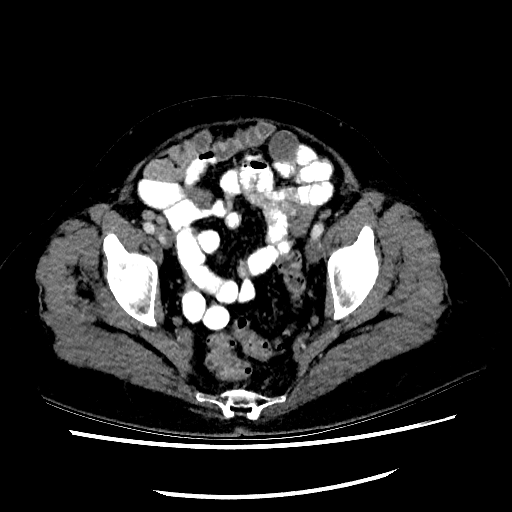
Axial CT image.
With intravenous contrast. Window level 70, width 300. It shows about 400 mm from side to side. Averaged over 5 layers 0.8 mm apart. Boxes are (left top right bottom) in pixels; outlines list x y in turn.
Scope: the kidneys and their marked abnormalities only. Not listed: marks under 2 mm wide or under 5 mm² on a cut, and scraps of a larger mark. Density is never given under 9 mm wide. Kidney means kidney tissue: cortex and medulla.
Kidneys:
No kidney is on this slice, which lies roughly 11 cm below the level of the kidneys.